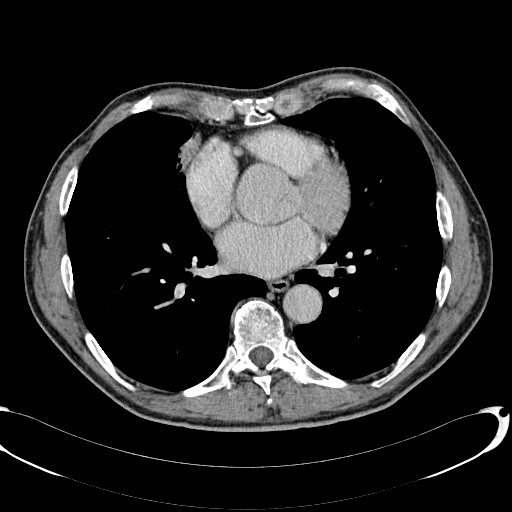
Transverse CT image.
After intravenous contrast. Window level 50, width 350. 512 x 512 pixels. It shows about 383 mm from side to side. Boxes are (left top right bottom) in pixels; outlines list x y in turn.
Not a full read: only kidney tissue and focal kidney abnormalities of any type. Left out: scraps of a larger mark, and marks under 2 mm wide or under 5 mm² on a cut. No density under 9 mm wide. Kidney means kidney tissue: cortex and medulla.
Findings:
No kidney is on this slice, which lies roughly 12 cm above the level of the kidneys.